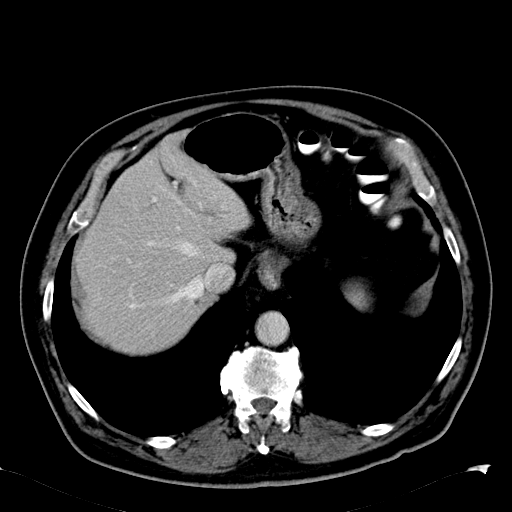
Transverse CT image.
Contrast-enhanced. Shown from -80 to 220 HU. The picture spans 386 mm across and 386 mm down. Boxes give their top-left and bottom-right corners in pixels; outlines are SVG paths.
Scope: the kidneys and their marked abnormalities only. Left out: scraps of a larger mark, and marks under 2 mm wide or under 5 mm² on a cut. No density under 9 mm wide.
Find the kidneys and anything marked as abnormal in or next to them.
No kidney is on this slice, which lies about 6 cm above the level of the kidney.